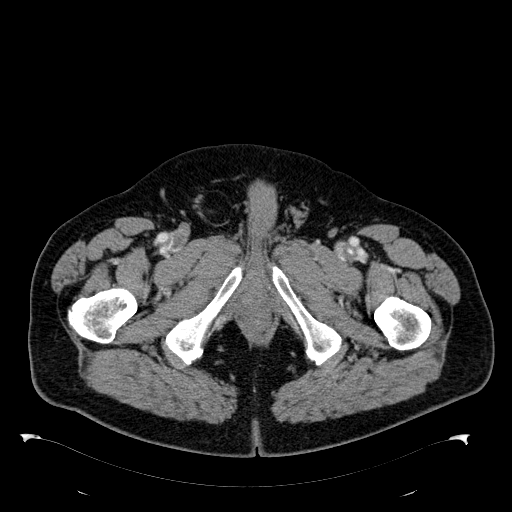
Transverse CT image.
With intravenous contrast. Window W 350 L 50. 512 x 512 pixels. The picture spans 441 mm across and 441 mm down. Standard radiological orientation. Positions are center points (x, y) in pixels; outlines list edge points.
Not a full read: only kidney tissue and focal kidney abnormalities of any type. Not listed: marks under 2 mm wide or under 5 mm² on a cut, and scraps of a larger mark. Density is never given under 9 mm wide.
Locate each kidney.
This slice is about 23 cm below the level of the kidneys and shows no kidney.
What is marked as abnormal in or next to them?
None.